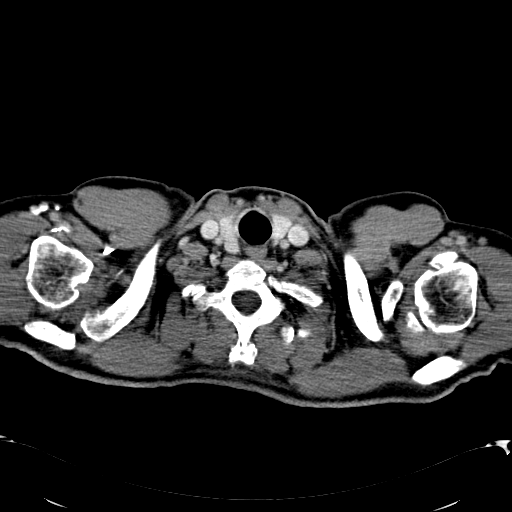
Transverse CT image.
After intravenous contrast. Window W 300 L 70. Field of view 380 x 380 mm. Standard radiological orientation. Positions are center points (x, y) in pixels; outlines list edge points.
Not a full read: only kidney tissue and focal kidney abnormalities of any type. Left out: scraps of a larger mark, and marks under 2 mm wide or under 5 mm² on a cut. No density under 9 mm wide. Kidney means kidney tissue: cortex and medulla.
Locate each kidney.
This slice is roughly 26 cm above the level of the kidneys and shows no kidney.
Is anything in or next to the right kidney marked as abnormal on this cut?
No.
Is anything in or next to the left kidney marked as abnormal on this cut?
No.